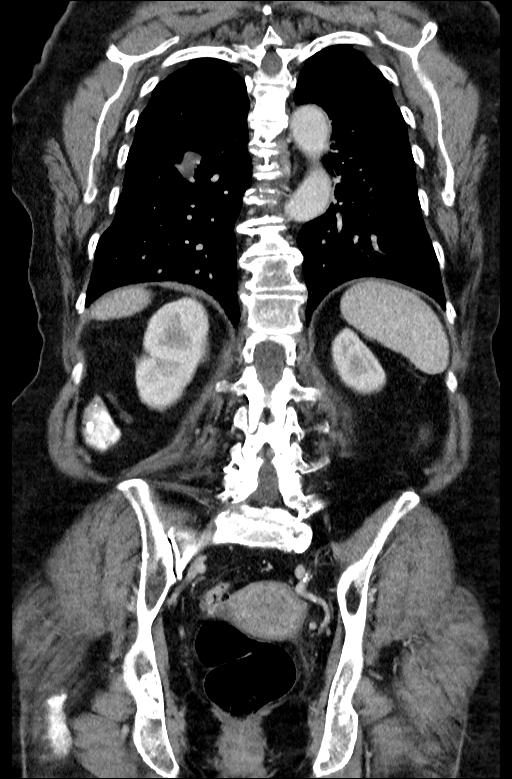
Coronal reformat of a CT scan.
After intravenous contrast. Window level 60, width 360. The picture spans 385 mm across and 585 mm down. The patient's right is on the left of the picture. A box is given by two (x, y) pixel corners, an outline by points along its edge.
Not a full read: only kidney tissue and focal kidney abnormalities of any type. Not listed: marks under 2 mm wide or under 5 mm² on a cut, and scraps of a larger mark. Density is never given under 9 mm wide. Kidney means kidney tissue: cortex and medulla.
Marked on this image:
Right kidney tissue: (133, 296)-(210, 411). The left renal parenchyma is at (331, 326)-(387, 395).
No abnormality is recorded in either kidney on this cut.